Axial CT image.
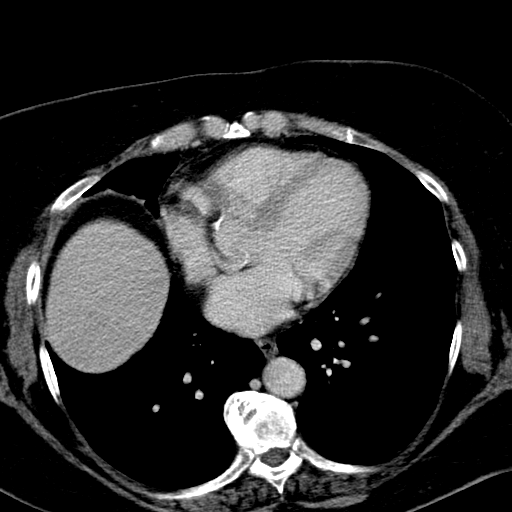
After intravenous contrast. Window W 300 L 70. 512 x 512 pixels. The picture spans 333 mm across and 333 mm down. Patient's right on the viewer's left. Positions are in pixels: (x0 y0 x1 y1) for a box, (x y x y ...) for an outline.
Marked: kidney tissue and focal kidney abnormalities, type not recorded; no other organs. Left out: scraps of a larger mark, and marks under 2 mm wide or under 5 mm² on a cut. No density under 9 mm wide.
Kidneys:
The slice lies above the level of the kidneys, by roughly 10 cm; no kidney tissue is cut.